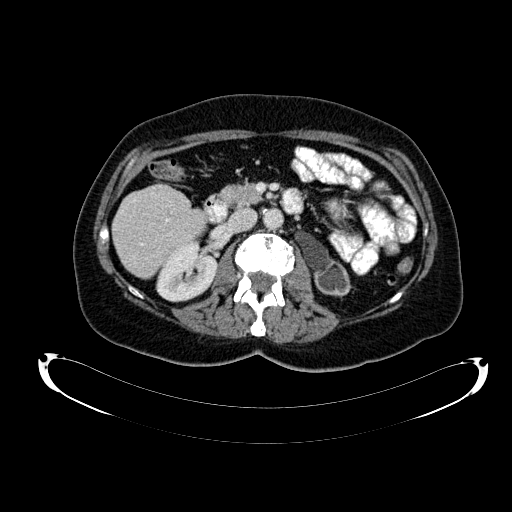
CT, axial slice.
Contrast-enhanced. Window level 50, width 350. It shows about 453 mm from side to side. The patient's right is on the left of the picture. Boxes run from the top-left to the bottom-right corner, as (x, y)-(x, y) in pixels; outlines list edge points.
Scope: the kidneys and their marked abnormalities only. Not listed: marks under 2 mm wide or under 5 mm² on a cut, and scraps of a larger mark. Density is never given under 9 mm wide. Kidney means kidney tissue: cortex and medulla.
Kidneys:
Right kidney tissue: outline (194, 242) (199, 244) (199, 255) (209, 255) (216, 260) (217, 270) (214, 279) (212, 280) (212, 283) (205, 292) (192, 298) (191, 300) (165, 300) (157, 292) (157, 281) (160, 271) (164, 267) (168, 258) (173, 253) (182, 246). Left kidney tissue: outline (335, 262) (341, 264) (346, 269) (349, 275) (350, 290) (345, 295) (332, 295) (325, 293) (318, 289) (315, 284) (314, 278) (315, 274) (318, 276) (321, 285) (324, 287) (330, 289) (339, 289) (343, 285) (345, 281) (344, 275) (342, 271) (334, 264), at the level of its lower third.
No focal abnormality is marked in either kidney on this image.